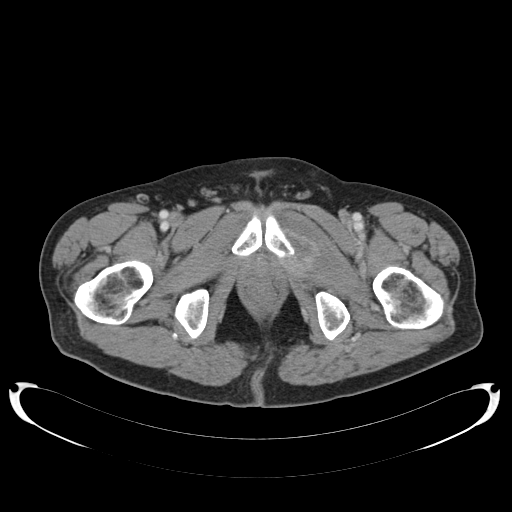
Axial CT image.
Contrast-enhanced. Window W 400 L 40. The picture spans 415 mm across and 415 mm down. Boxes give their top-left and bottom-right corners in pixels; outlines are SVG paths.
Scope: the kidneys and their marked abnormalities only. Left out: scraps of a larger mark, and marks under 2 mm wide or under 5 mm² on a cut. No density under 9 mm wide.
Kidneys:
The slice lies below the level of the kidneys, by about 22 cm; no kidney tissue is cut.